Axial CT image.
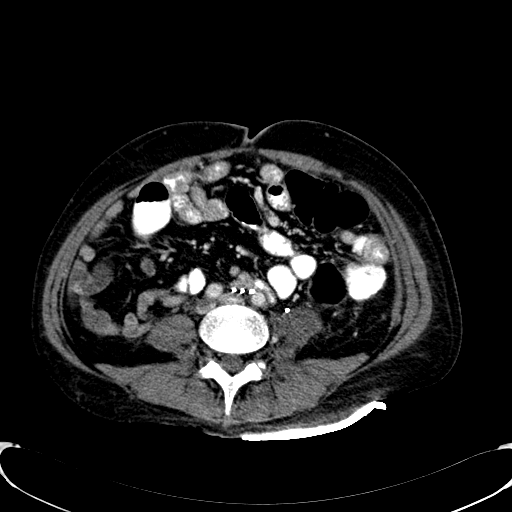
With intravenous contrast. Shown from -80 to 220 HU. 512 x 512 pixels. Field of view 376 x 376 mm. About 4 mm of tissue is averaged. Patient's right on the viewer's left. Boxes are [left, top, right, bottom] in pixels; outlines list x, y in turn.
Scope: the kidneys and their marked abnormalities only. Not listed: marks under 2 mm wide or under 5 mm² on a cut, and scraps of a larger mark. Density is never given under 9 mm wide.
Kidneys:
No kidney is on this slice, which lies less than 3 cm below the level of the kidneys.